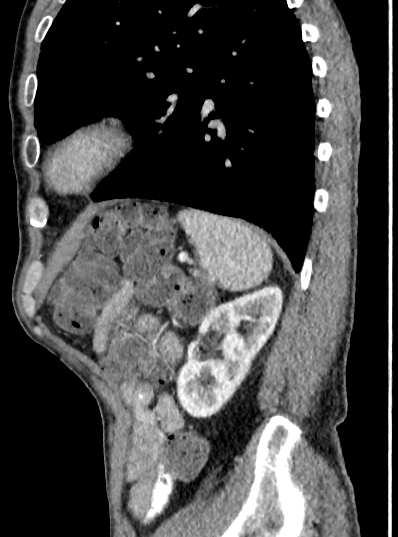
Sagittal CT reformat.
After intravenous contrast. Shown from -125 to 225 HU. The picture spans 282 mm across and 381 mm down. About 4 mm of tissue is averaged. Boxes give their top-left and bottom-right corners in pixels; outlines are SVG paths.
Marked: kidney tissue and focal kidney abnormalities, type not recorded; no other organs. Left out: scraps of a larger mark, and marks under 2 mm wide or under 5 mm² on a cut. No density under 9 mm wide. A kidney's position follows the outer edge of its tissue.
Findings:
Left kidney tissue: outline M269 286H274L281 289L283 296L282 309L271 334L252 361L247 376L230 399L218 412L207 418L193 417L182 406L179 400L177 389L180 369L187 360L188 348L192 342H197L205 357H220L222 355L223 346V335L214 331H211L204 334L200 331L201 324L217 306L226 304L243 295L249 294L258 289Z.
The left kidney shows no marked focal lesion here.